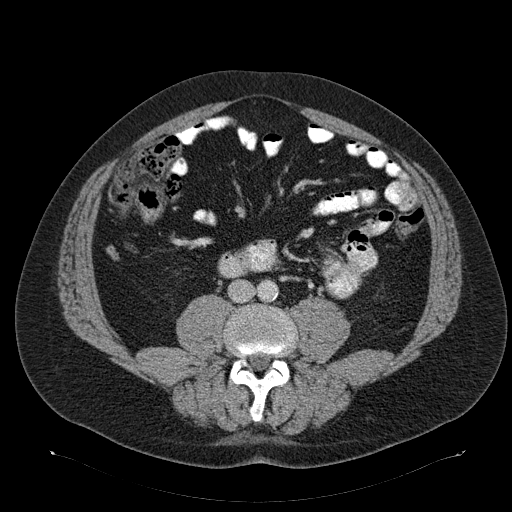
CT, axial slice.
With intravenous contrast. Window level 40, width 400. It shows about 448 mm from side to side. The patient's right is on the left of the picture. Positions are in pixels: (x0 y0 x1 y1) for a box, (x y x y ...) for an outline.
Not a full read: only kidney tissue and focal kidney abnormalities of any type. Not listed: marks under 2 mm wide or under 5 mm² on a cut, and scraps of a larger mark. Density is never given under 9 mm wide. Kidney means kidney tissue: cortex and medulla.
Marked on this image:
The slice lies below the level of the kidneys, by less than 3 cm; no kidney tissue is cut.